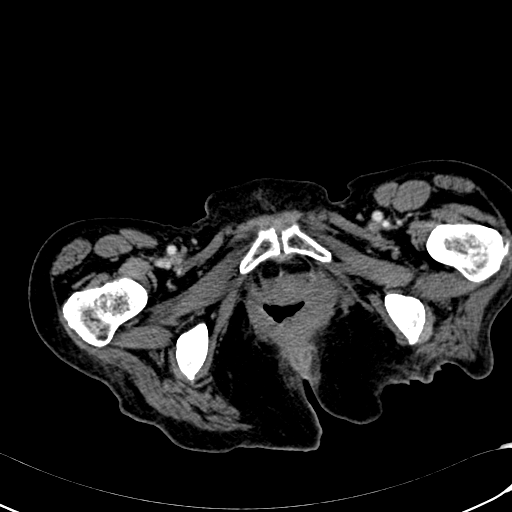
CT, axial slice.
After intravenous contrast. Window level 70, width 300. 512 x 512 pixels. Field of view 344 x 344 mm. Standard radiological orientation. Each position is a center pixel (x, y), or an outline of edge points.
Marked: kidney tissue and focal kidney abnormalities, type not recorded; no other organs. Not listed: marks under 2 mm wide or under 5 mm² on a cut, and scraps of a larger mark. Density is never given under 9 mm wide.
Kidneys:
The slice lies below the level of the kidneys, by roughly 20 cm; no kidney tissue is cut.